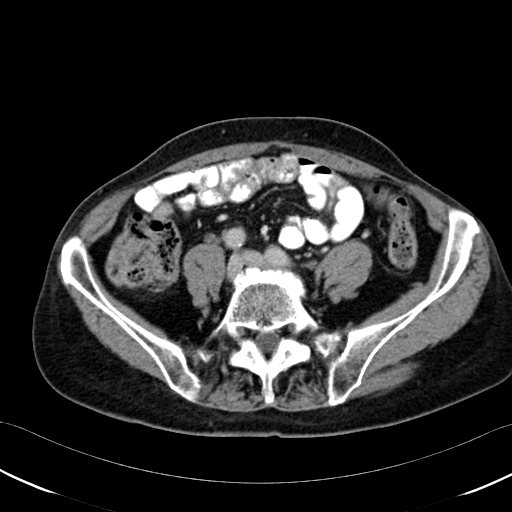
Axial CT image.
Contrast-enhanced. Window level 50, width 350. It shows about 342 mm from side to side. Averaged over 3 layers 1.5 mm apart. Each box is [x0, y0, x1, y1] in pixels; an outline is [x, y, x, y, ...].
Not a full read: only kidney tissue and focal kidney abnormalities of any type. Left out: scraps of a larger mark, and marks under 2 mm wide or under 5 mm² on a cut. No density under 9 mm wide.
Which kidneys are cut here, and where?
The slice lies below the level of the kidneys, by about 3 cm; no kidney tissue is cut.
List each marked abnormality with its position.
None.